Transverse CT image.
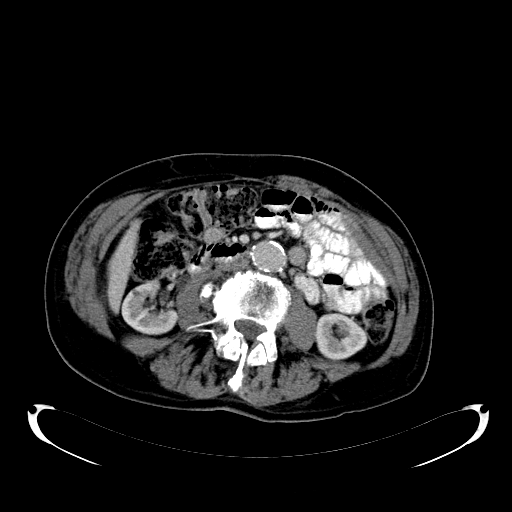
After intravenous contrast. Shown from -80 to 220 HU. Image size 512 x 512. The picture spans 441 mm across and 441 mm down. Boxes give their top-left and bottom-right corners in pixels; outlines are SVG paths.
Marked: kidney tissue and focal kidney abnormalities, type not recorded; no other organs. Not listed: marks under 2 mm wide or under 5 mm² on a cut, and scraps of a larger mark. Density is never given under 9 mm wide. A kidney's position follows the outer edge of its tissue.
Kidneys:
The right renal parenchyma is at x1=120 y1=278 x2=180 y2=338. The left renal parenchyma is at x1=314 y1=311 x2=370 y2=362; the slice crosses its lower pole.
[{"finding": "focal lesion", "kidney": "right", "site": "anterolateral part", "size": "8 x 5 mm", "location": "x1=131 y1=290 x2=142 y2=298"}]
No focal lesion is recorded in the left kidney on this cut.